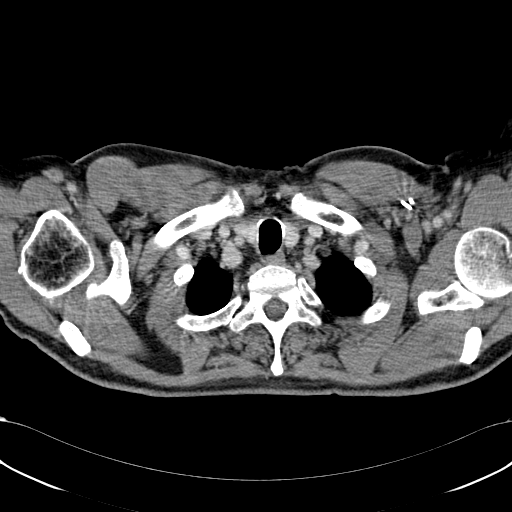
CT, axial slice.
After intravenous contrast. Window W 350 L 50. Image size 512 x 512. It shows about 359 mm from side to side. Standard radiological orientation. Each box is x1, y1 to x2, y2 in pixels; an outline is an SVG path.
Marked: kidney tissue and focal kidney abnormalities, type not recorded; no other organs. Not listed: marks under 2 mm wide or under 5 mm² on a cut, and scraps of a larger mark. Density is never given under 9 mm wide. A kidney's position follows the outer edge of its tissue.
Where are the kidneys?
This slice is about 27 cm above the level of the kidneys and shows no kidney.
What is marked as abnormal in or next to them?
None.